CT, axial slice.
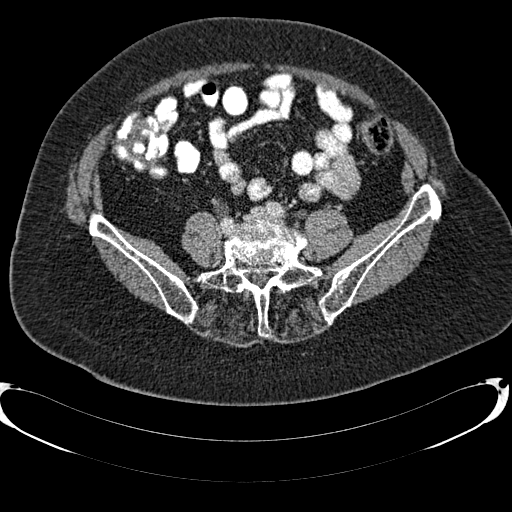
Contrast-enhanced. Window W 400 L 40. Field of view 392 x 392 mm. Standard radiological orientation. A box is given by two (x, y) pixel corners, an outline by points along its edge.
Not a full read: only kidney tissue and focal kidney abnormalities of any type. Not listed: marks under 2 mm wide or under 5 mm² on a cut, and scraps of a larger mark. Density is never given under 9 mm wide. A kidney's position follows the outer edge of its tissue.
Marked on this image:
This slice is about 4 cm below the level of the kidneys and shows no kidney.